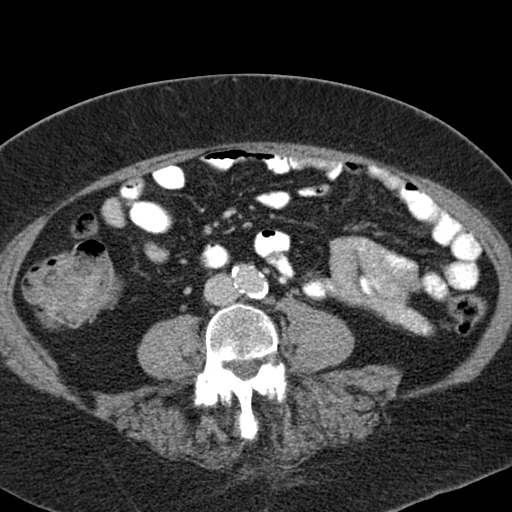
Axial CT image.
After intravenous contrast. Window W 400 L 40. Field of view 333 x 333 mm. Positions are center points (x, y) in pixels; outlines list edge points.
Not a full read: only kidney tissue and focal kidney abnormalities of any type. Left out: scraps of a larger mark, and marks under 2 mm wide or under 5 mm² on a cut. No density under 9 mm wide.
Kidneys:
This slice is less than 3 cm below the level of the kidneys and shows no kidney.